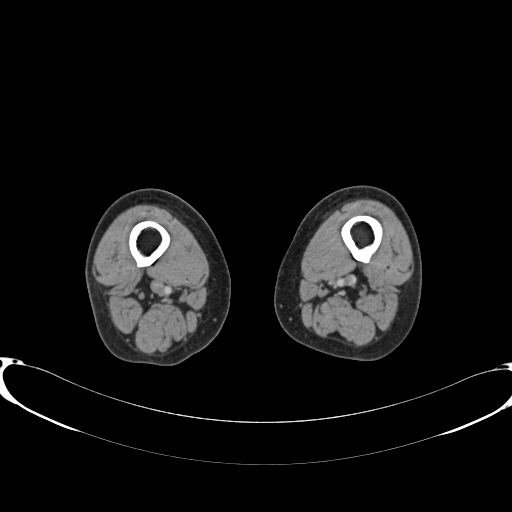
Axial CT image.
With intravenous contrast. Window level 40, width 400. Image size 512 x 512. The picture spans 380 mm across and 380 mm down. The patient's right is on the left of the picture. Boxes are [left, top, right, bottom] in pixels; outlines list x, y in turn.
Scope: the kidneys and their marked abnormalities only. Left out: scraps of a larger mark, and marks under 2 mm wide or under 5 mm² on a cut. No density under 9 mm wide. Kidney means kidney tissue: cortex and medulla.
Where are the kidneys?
This slice is about 44 cm below the level of the kidneys and shows no kidney.
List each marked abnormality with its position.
None.